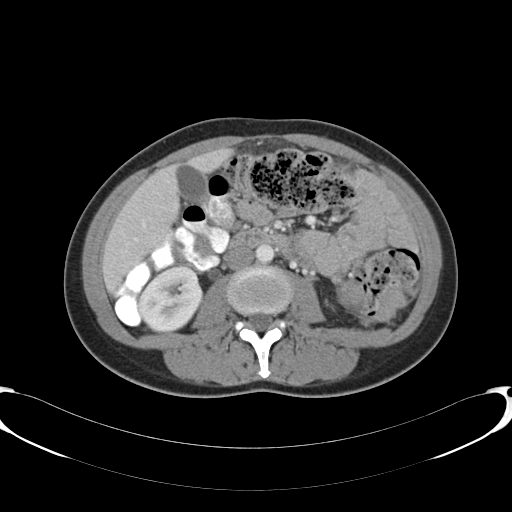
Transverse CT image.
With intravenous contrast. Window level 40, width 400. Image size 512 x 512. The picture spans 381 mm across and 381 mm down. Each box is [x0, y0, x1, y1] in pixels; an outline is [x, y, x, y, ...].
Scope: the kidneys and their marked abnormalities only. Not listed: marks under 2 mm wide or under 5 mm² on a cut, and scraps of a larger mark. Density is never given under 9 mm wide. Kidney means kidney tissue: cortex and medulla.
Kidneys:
Right kidney tissue: outline [179, 267, 189, 268, 196, 275, 199, 282, 199, 286, 202, 290, 202, 299, 190, 319, 185, 324, 171, 331, 155, 330, 149, 326, 147, 321, 143, 317, 140, 310, 140, 299, 146, 288, 155, 278, 168, 270]; the slice crosses its lower third. No left kidney tissue is outlined on this cut, only the lesion.
- Lesion of the left kidney, 20 x 18 mm, at [336, 281, 364, 309].
No lesion is recorded in the right kidney on this cut.